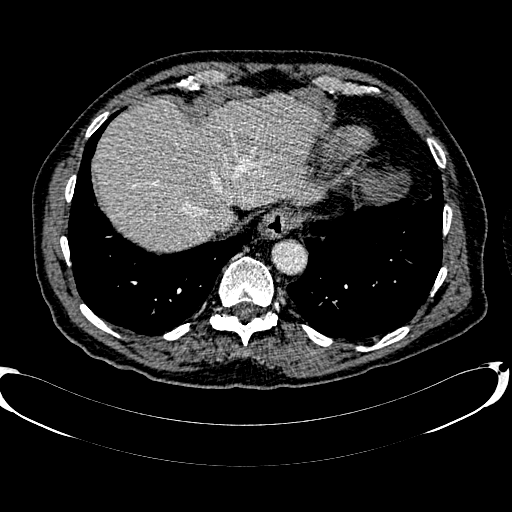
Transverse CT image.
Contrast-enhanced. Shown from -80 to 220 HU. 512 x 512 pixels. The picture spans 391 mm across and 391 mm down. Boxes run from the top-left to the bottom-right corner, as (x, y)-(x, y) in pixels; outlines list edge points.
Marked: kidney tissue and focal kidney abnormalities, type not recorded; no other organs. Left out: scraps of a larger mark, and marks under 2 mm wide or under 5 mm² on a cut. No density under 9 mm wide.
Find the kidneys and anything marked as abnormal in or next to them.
This slice is about 5 cm above the level of the kidneys and shows no kidney.